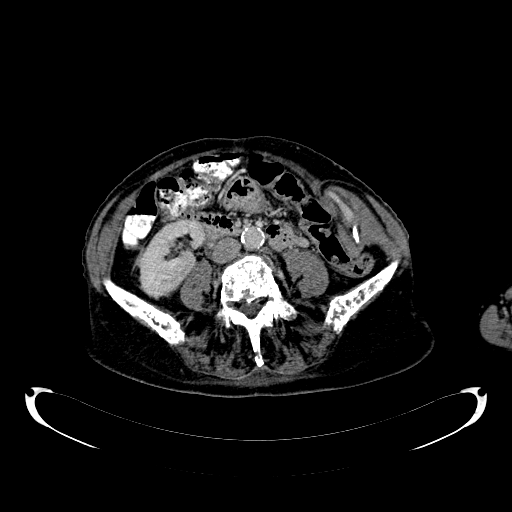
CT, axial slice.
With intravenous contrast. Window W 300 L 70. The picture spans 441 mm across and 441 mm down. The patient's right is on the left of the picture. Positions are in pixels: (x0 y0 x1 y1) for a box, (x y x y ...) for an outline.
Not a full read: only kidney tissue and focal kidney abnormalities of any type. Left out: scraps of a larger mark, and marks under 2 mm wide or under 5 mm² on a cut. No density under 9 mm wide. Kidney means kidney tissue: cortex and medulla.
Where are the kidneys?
Right kidney tissue: outline (185 219 197 221 201 224 205 236 204 243 201 247 193 249 191 248 191 237 188 234 186 234 177 239 175 246 170 251 170 253 163 258 165 260 171 260 176 257 181 251 189 249 195 257 194 266 190 273 174 292 159 297 149 297 146 295 141 286 140 260 142 254 145 248 159 230 171 222). The left kidney is not seen on this cut.
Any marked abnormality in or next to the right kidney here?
No. The right kidney shows no marked lesion here.
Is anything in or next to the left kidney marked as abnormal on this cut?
No.